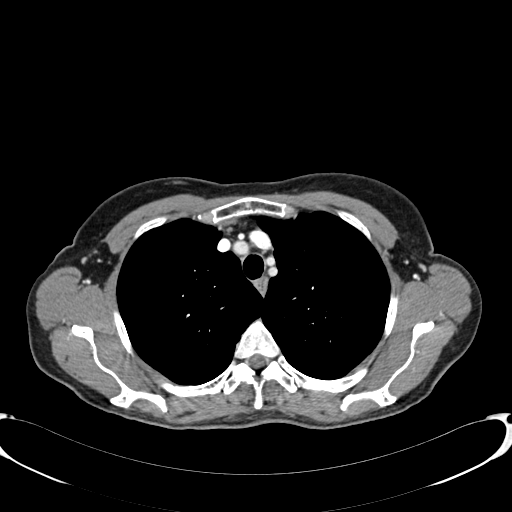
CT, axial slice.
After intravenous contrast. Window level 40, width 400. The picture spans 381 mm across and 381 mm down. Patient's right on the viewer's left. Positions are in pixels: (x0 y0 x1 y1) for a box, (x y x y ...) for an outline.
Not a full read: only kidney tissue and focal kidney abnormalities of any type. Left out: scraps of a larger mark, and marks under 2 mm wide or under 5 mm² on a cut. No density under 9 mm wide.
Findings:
This slice is roughly 23 cm above the level of the kidneys and shows no kidney.